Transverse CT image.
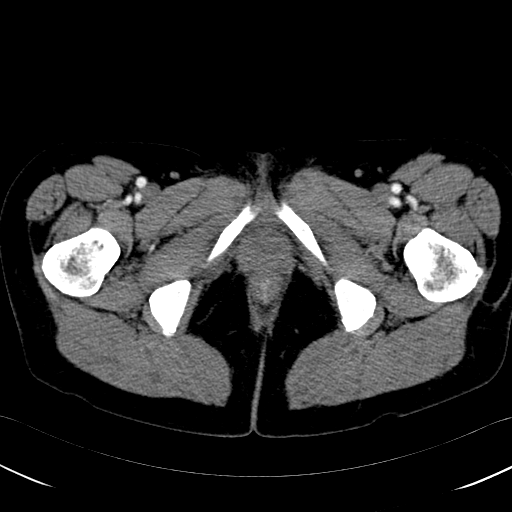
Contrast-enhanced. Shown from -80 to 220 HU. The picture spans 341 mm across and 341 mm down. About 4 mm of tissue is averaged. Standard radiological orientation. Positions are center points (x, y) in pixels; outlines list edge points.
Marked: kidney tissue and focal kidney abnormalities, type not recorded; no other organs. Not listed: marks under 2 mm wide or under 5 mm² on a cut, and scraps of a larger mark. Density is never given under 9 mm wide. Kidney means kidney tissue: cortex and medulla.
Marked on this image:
This slice is roughly 23 cm below the level of the kidneys and shows no kidney.